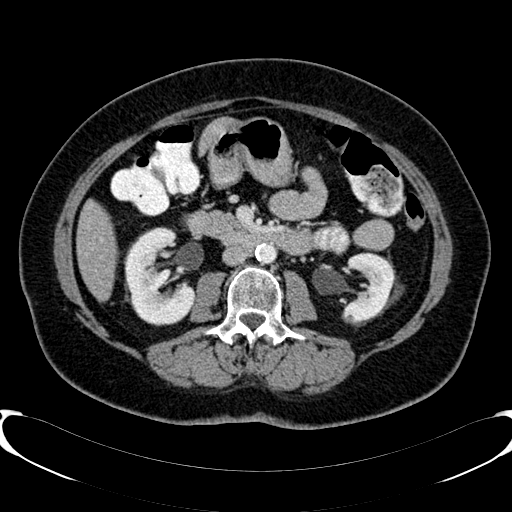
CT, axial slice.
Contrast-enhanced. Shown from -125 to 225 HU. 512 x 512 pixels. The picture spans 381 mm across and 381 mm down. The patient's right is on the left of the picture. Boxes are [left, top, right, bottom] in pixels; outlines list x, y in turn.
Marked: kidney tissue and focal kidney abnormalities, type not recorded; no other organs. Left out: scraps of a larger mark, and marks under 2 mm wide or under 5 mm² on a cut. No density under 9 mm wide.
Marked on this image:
Right kidney [124, 226, 196, 326]. Left kidney [342, 251, 396, 327].
| Finding | Site and notes | Size | Density | Location |
|---|---|---|---|---|
| lesion, left kidney | posteromedial part | 6 mm | - | [345, 314, 355, 324] |
No focal abnormality is marked in the right kidney on this image.